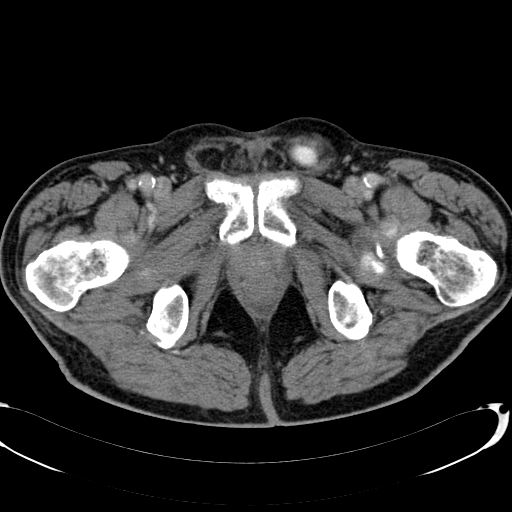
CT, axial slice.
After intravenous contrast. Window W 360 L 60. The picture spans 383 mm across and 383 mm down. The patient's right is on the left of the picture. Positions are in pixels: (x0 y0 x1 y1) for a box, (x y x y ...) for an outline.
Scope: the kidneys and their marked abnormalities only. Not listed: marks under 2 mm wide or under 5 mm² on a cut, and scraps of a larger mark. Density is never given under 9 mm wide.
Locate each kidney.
This slice is about 14 cm below the level of the kidneys and shows no kidney.
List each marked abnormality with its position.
None.